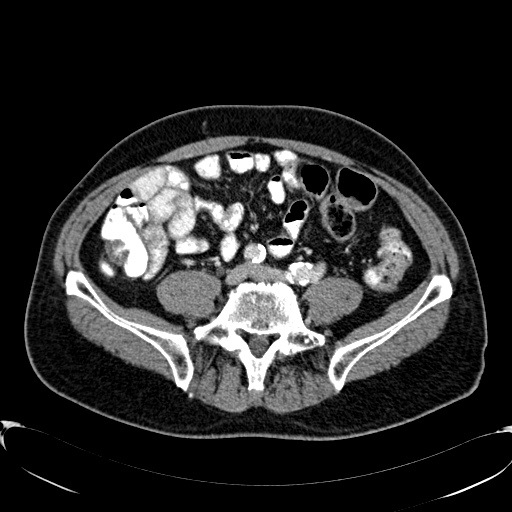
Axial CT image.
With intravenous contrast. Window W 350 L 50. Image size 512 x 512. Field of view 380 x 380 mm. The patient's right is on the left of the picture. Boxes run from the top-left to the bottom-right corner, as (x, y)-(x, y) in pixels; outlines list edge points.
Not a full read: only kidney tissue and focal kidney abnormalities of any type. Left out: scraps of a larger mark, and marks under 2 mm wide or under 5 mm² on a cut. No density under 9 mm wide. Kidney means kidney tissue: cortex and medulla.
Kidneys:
The slice lies below the level of the kidney, by about 5 cm; no kidney tissue is cut.